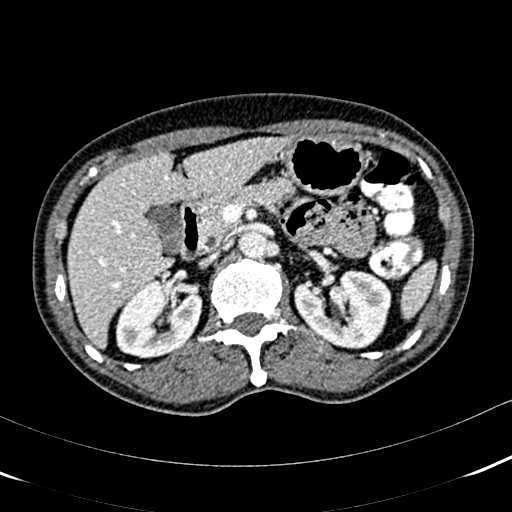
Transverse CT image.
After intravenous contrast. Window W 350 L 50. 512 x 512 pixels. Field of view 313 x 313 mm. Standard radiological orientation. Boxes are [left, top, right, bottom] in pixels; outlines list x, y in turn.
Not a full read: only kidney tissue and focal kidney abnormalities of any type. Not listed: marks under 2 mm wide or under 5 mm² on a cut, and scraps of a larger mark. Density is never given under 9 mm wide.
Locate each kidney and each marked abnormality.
Right kidney tissue: [115, 280, 204, 360]; the slice crosses its middle third. Left kidney tissue: [292, 268, 393, 350], cut through its middle third.
No focal abnormality is marked in either kidney on this image.